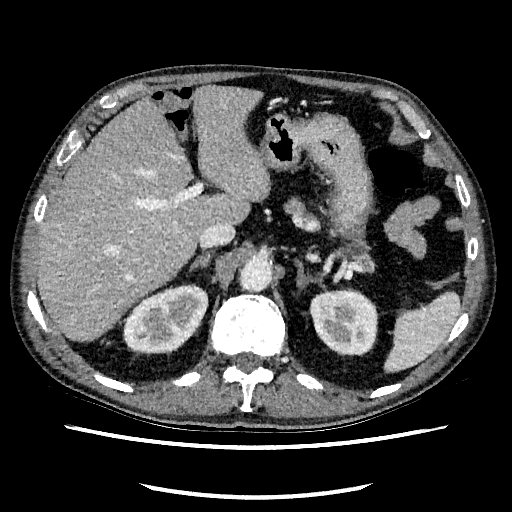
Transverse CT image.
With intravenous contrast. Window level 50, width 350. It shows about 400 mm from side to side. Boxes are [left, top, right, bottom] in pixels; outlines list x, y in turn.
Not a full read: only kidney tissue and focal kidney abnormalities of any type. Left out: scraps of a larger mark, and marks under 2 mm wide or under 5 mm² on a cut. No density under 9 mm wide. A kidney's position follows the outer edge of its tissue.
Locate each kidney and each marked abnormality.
Right kidney tissue: outline [183, 285, 195, 285, 196, 287, 204, 291, 207, 297, 208, 296, 208, 304, 205, 314, 202, 317, 200, 324, 198, 325, 195, 332, 189, 336, 182, 346, 180, 346, 177, 349, 173, 349, 172, 351, 167, 351, 163, 353, 149, 353, 142, 351, 134, 351, 129, 347, 128, 344, 125, 342, 124, 326, 125, 321, 132, 313, 134, 308, 147, 298, 167, 291, 168, 289, 182, 287], cut through its upper pole. Left kidney tissue: outline [339, 291, 353, 291, 361, 293, 375, 306, 376, 313, 378, 314, 378, 319, 376, 320, 376, 335, 374, 343, 372, 344, 369, 351, 363, 353, 362, 355, 340, 355, 339, 353, 333, 351, 332, 349, 326, 346, 323, 340, 319, 337, 319, 335, 316, 332, 314, 318, 311, 315, 312, 300, 321, 293]; the slice crosses its upper pole.
No focal lesion is recorded in either kidney on this cut.